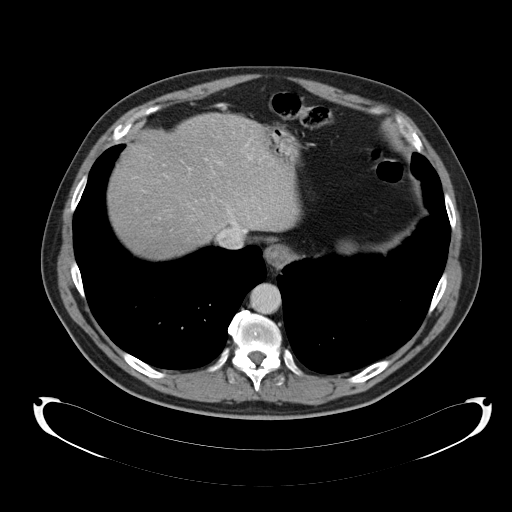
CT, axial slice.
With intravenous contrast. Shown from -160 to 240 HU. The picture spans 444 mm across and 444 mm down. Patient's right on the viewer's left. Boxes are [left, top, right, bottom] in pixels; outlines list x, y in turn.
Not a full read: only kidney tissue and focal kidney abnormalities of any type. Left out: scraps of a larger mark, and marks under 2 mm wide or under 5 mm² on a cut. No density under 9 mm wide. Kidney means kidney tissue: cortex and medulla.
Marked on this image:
The slice lies above the level of the kidneys, by roughly 7 cm; no kidney tissue is cut.